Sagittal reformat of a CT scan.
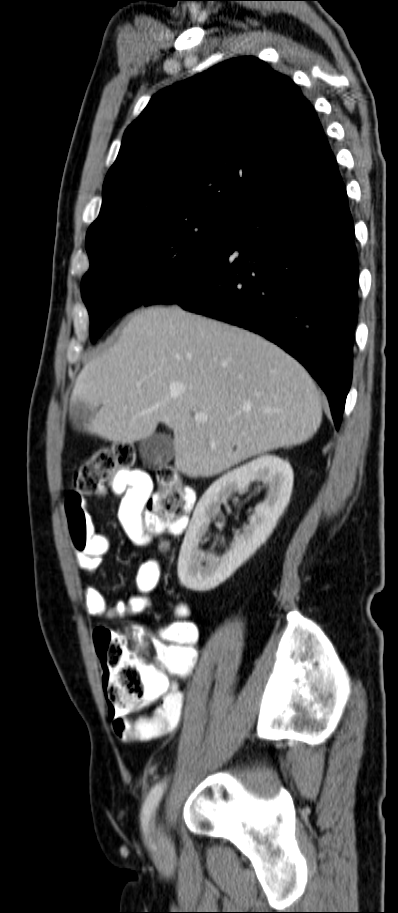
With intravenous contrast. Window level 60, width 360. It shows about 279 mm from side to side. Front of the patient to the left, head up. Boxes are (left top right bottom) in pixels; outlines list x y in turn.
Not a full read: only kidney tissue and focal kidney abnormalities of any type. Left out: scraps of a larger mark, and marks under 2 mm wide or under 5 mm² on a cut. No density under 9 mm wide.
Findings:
The right renal parenchyma is at (176 454 295 594).
No abnormality is recorded in the right kidney on this cut.